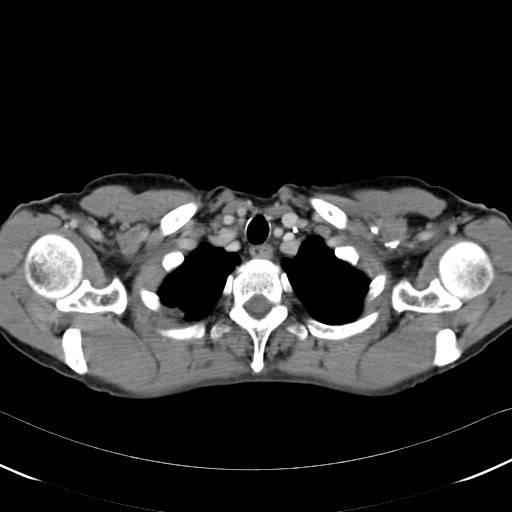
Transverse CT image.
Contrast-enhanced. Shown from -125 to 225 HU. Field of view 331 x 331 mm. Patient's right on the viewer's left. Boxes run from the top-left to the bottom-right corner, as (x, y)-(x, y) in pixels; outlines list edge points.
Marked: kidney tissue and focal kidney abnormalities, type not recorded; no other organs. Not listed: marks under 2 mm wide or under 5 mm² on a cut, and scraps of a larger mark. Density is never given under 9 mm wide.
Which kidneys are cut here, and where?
This slice is roughly 23 cm above the level of the kidneys and shows no kidney.
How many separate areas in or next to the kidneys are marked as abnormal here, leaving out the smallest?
None.